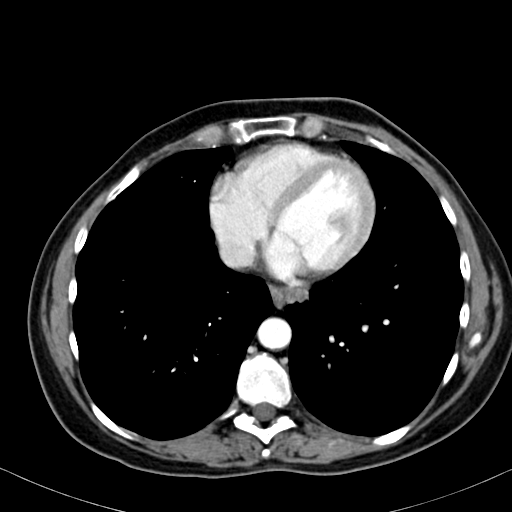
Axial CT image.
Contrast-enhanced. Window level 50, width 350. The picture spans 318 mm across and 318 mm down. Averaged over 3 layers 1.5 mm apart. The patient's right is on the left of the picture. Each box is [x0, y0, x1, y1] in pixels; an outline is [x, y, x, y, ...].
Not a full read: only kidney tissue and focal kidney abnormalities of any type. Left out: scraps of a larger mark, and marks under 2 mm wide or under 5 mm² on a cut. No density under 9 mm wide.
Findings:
The slice lies above the level of the kidneys, by about 8 cm; no kidney tissue is cut.